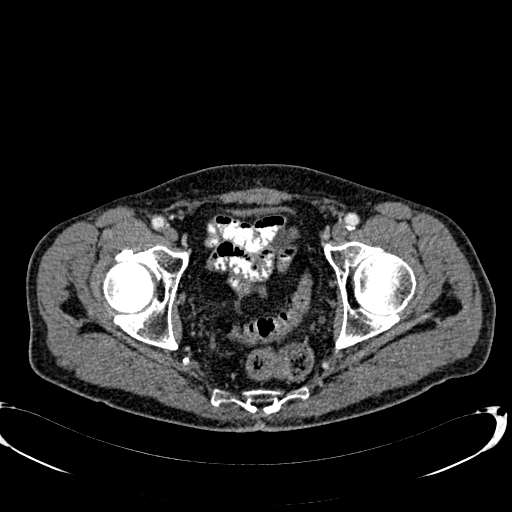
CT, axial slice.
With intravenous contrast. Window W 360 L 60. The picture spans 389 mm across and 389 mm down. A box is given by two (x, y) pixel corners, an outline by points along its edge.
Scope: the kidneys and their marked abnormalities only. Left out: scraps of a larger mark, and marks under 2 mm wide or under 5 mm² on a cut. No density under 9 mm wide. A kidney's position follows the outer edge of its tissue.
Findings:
No kidney is on this slice, which lies about 16 cm below the level of the kidney.